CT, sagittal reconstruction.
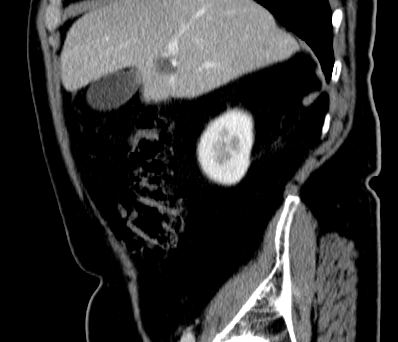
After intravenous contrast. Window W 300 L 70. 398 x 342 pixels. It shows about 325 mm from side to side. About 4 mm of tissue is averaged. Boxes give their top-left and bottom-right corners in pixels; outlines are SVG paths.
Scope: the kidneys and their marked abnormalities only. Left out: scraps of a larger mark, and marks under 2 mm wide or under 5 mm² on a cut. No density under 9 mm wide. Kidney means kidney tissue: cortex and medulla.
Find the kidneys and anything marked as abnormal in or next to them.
Right kidney tissue: x1=196 y1=107 x2=255 y2=187.